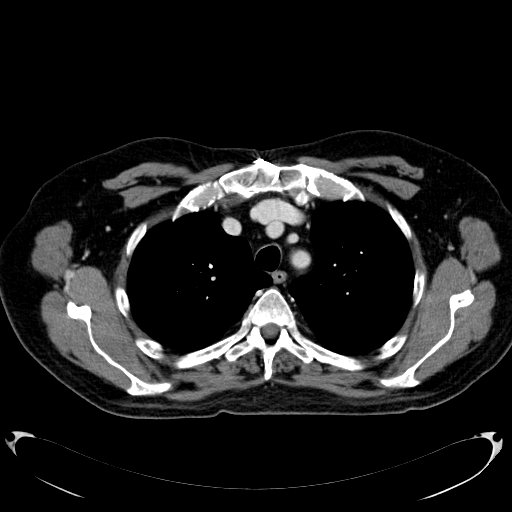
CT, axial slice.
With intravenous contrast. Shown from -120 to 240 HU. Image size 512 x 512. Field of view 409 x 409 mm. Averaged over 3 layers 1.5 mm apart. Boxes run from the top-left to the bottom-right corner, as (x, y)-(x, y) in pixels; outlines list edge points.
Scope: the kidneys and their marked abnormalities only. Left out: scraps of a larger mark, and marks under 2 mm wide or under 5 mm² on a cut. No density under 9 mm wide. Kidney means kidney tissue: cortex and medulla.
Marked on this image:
The slice lies above the level of the kidneys, by about 19 cm; no kidney tissue is cut.